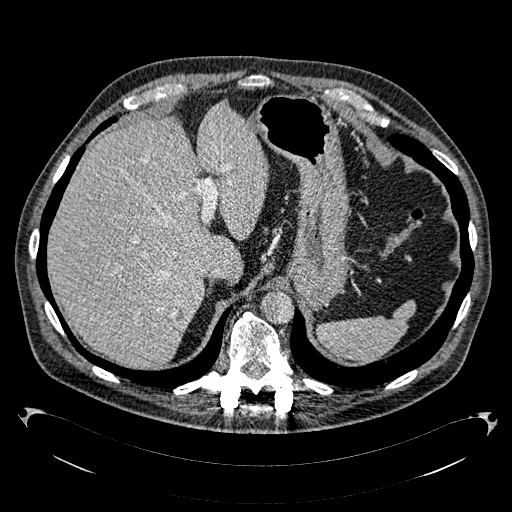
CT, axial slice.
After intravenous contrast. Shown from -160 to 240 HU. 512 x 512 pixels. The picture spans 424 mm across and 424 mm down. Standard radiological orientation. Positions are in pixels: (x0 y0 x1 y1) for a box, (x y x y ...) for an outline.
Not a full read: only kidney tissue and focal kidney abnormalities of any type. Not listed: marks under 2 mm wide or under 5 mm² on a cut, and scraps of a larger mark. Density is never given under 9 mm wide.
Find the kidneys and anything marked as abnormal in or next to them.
No kidney is on this slice, which lies about 3 cm above the level of the kidney.